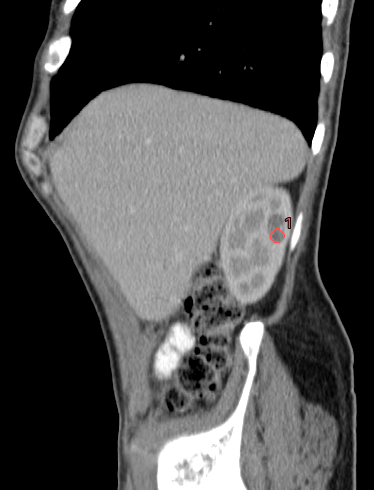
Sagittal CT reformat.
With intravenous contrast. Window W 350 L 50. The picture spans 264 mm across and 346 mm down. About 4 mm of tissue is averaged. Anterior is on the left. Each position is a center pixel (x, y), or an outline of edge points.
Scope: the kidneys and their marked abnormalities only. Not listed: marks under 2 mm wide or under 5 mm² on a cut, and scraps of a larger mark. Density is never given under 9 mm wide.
Right kidney tissue: outline (263, 187) (278, 187) (282, 189) (290, 197) (292, 203) (293, 221) (287, 244) (285, 247) (284, 258) (270, 289) (260, 301) (252, 304) (241, 304) (238, 303) (229, 292) (226, 277) (222, 269) (222, 232) (226, 218) (232, 212) (237, 202) (244, 196).
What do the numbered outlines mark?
1. Abnormality of the right kidney, posterior middle third, 8 x 8 mm.